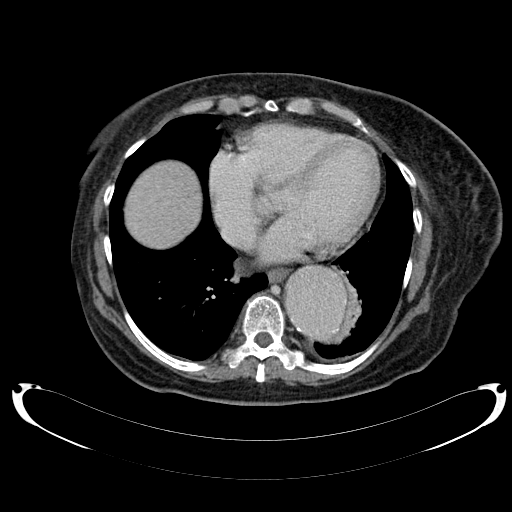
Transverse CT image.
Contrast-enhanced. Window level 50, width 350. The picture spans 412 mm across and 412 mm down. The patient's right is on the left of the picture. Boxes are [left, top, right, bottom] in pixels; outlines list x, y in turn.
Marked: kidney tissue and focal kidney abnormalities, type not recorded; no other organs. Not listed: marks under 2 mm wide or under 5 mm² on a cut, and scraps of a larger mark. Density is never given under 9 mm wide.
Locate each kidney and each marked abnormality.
This slice is about 8 cm above the level of the kidneys and shows no kidney.